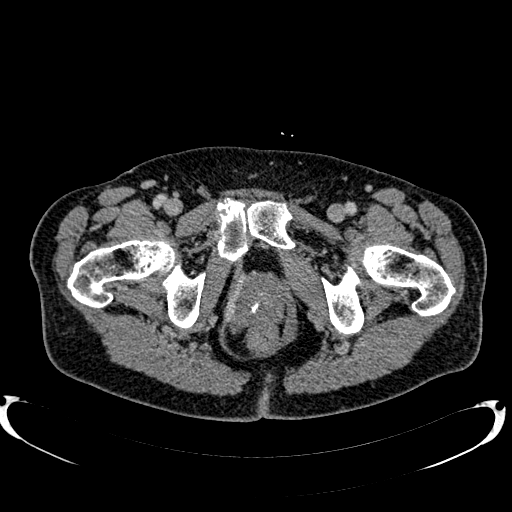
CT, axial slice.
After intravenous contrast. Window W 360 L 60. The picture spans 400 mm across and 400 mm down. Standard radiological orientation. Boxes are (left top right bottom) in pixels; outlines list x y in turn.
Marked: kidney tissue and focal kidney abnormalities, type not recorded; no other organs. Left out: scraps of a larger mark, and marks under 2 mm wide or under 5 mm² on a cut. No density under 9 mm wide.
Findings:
This slice is about 19 cm below the level of the kidneys and shows no kidney.